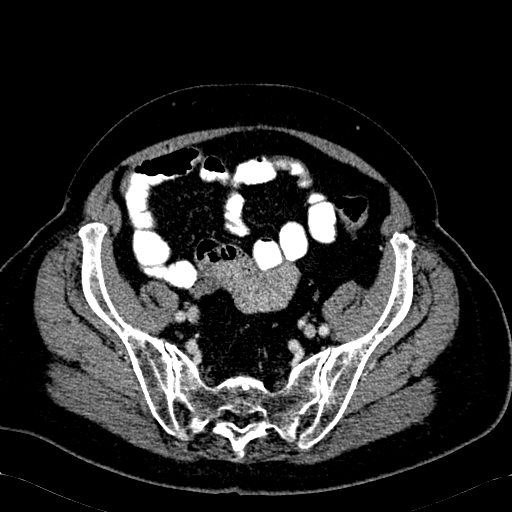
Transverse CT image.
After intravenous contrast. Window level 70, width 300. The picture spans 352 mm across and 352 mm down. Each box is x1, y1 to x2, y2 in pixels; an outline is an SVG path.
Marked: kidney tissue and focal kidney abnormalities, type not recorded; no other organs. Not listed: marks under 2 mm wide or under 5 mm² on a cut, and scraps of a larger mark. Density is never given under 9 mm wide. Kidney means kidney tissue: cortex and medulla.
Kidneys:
The slice lies below the level of the kidney, by about 9 cm; no kidney tissue is cut.